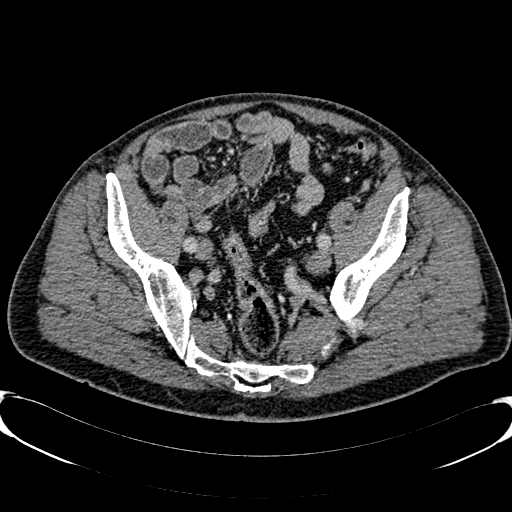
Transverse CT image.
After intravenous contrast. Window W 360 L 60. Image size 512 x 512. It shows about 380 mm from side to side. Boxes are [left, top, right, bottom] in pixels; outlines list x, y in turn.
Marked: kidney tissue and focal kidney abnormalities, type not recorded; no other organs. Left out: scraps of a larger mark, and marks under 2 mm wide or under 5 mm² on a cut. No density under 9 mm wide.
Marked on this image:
No kidney is on this slice, which lies about 10 cm below the level of the kidneys.